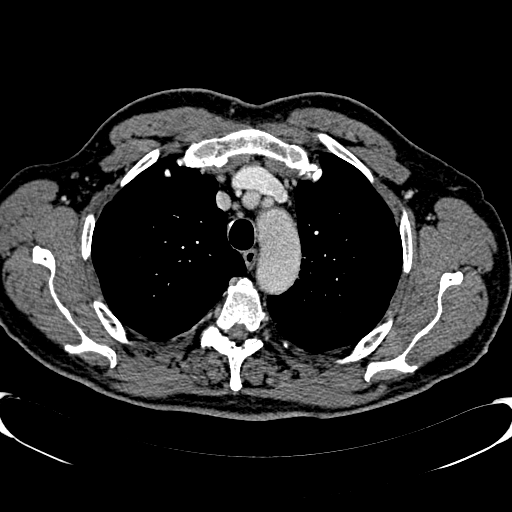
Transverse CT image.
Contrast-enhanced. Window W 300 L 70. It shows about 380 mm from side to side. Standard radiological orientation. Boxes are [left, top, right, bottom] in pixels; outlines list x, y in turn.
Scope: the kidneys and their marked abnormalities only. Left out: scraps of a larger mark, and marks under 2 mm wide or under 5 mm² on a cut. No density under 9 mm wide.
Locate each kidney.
The slice lies above the level of the kidneys, by about 22 cm; no kidney tissue is cut.
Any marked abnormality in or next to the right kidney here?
No.
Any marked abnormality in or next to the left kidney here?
No.